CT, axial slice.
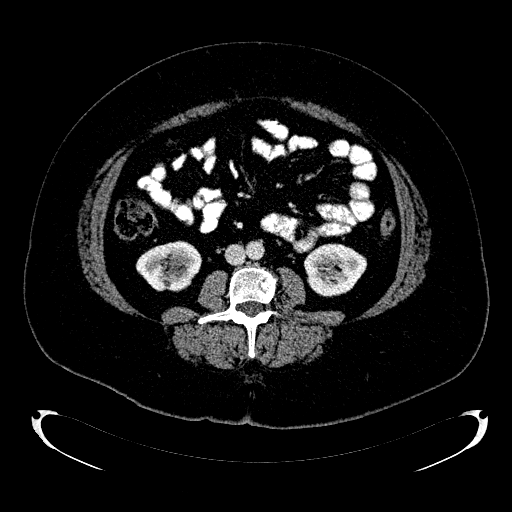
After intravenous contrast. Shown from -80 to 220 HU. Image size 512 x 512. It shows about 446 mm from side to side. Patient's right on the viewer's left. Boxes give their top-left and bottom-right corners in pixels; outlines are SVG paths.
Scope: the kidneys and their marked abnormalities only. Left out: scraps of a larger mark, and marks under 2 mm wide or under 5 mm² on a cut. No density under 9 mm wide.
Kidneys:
Right kidney x1=135 y1=240 x2=203 y2=293; the slice crosses its lower pole. Left kidney tissue: x1=302 y1=242 x2=368 y2=298; the slice crosses its lower pole.
- Focal abnormality of the right kidney, posterior part, 8 x 6 mm, at x1=162 y1=279 x2=172 y2=288.
- Focal abnormality of the right kidney, at x1=170 y1=262 x2=187 y2=275; only its edge is cut here.
No focal abnormality is marked in the left kidney on this image.